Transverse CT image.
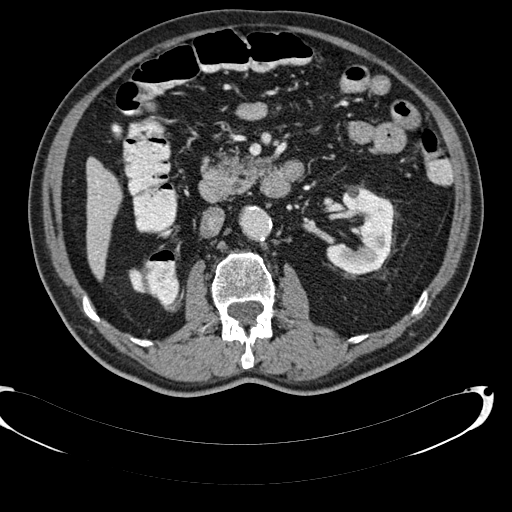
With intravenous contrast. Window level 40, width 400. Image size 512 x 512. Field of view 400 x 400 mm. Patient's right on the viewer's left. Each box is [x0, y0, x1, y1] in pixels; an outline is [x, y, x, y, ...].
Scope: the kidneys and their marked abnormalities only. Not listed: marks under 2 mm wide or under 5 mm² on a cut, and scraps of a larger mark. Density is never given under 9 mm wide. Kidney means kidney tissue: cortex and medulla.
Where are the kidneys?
There is no right kidney. Left kidney tissue: outline [357, 186, 361, 186, 378, 196, 385, 198, 393, 207, 394, 218, 392, 227, 392, 244, 390, 247, 390, 252, 387, 260, 376, 270, 366, 273, 352, 274, 336, 266, 329, 259, 327, 250, 330, 245, 333, 244, 342, 243, 353, 249, 356, 249, 363, 244, 364, 238, 362, 230, 369, 218, 369, 216, 362, 211, 354, 212, 350, 210, 344, 204, 343, 201, 345, 192, 351, 197, 355, 197, 358, 194]; the slice crosses its middle third.
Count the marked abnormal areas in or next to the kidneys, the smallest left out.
One.
- Abnormality of the left kidney, anterior part, 10 mm, at [346, 185, 359, 199].